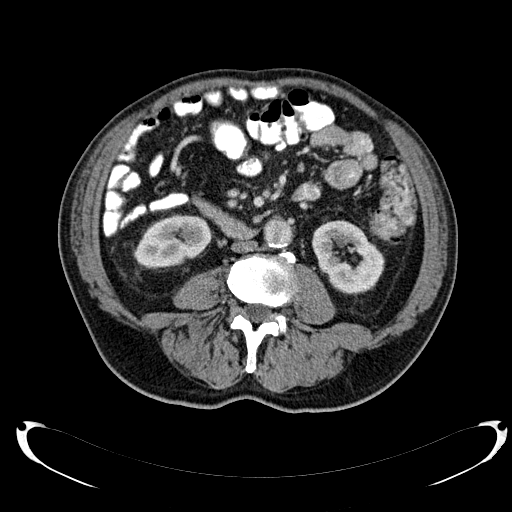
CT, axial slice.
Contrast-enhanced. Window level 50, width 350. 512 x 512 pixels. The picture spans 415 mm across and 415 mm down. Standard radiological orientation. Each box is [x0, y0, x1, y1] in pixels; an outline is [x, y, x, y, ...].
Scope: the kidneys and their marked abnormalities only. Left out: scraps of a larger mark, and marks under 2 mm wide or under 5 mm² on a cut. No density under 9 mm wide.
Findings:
Right kidney [133, 214, 213, 269]; the slice crosses its lower third. The left renal parenchyma is at [310, 219, 386, 296], cut through its lower third.
The right kidney shows no marked abnormality here.